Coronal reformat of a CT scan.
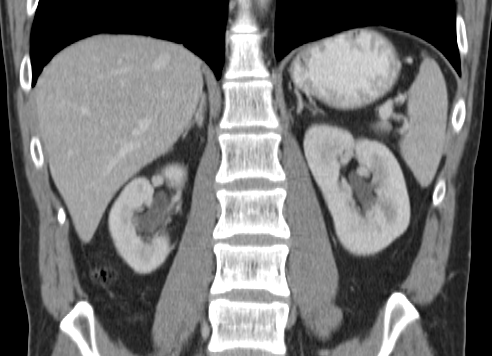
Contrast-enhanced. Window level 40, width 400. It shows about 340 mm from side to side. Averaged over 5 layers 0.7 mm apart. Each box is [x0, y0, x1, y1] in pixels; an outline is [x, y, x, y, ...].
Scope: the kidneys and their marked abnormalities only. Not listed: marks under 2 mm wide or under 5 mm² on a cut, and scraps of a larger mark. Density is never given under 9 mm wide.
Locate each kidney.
Right kidney tissue: in two parts, outline [135, 178, 147, 178, 149, 180, 149, 183, 153, 187, 153, 193, 134, 212, 132, 219, 133, 227, 145, 241, 149, 242, 157, 236, 164, 236, 168, 242, 165, 258, 162, 264, 154, 271, 148, 274, 140, 274, 135, 271, 122, 258, 114, 243, 113, 236, 109, 226, 110, 211, 113, 205, 124, 188] and outline [174, 165, 181, 167, 184, 170, 183, 182, 179, 187, 168, 185, 167, 184, 168, 180, 165, 177, 164, 174, 165, 169, 167, 169]. Left kidney [302, 124, 413, 257].
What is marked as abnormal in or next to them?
The left kidney shows no marked abnormality here.